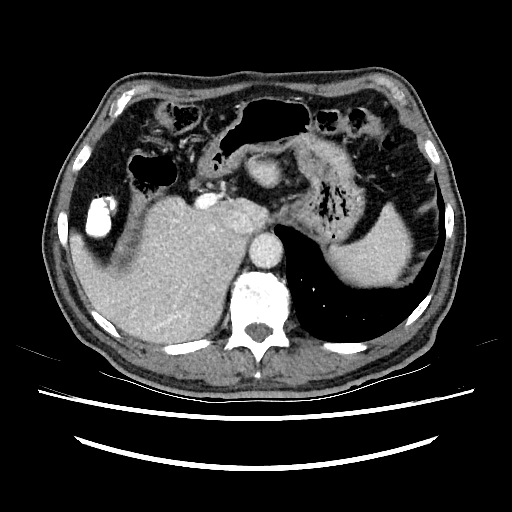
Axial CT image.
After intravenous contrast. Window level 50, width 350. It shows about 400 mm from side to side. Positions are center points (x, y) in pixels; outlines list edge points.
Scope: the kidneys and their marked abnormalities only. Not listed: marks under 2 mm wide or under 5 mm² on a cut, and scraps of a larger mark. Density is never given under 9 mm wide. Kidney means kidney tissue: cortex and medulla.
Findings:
The slice lies above the level of the kidneys, by less than 3 cm; no kidney tissue is cut.